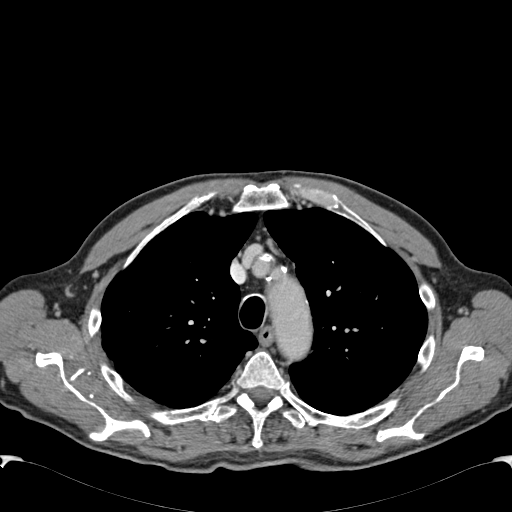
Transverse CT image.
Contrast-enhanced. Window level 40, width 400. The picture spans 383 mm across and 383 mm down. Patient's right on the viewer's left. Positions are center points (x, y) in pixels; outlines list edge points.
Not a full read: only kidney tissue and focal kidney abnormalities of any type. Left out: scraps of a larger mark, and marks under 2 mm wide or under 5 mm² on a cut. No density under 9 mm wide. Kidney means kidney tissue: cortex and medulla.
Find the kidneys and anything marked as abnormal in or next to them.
The slice lies above the level of the kidneys, by about 19 cm; no kidney tissue is cut.